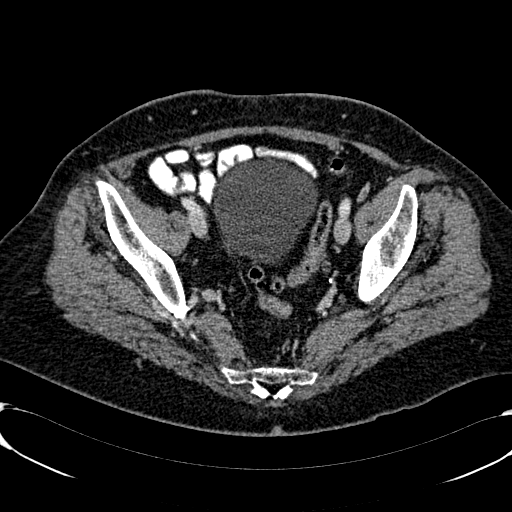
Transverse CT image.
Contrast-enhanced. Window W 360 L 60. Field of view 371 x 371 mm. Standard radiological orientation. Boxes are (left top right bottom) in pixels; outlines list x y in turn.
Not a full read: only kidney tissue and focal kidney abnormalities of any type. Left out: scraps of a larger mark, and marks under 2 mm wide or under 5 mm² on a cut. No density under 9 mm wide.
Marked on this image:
This slice is about 11 cm below the level of the kidneys and shows no kidney.